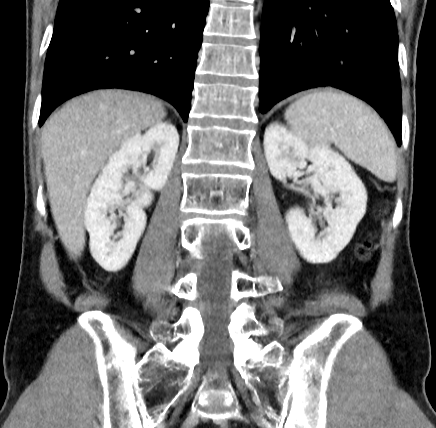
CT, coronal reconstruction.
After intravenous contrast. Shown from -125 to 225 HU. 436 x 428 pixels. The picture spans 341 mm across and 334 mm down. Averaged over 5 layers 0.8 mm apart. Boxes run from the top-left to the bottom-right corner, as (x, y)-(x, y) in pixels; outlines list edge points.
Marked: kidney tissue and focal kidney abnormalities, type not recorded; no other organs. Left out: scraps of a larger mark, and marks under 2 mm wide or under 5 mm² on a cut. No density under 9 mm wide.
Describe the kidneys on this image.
Right kidney tissue: (83, 122)-(181, 273). Left kidney tissue: (262, 122)-(369, 266).
No focal abnormality is marked in either kidney on this image.